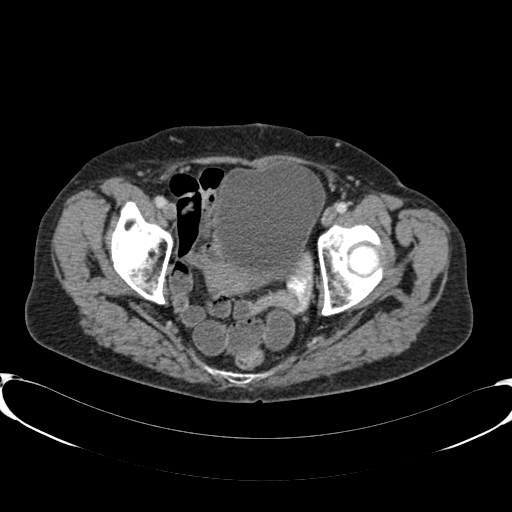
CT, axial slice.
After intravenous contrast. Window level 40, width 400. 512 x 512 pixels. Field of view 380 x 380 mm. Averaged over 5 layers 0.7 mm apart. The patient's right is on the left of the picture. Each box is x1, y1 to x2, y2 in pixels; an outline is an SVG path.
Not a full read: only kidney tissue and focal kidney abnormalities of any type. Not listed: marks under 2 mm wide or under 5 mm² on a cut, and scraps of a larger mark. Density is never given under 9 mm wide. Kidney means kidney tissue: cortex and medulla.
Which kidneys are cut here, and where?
The slice lies below the level of the kidney, by roughly 11 cm; no kidney tissue is cut.
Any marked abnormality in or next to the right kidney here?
No.
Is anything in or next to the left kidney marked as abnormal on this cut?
No.